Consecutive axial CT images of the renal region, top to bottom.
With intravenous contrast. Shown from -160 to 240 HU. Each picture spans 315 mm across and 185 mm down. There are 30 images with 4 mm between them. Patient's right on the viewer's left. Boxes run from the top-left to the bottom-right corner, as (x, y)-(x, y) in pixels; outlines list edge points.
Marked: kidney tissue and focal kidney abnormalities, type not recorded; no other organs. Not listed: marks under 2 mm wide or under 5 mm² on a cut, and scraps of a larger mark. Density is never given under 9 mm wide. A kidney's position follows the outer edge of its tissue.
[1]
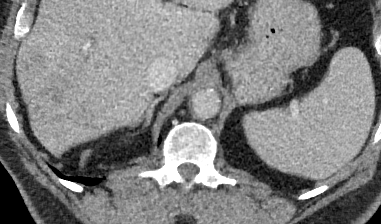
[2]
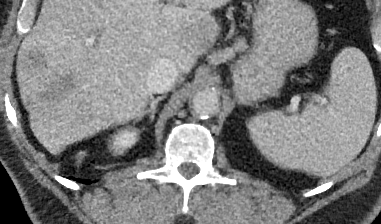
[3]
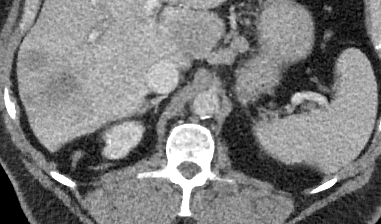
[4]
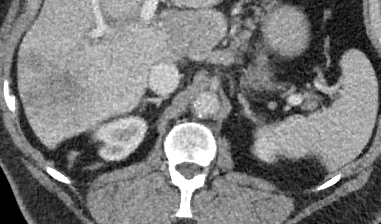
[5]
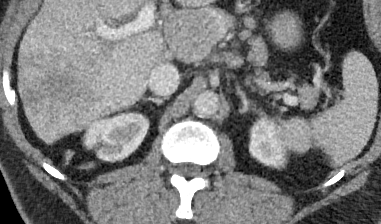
Right kidney: first seen on image 2. Left kidney: first seen on image 4. Image 4: right kidney (91, 116)-(148, 163) and left kidney (252, 130)-(278, 165). No focal abnormality is marked on images 1 to 5.
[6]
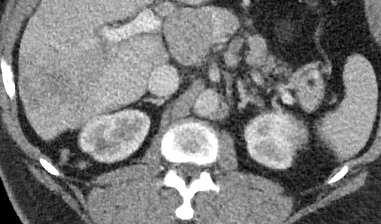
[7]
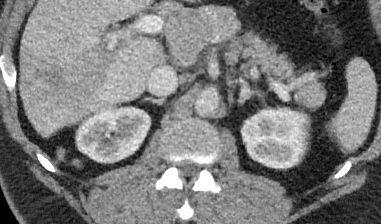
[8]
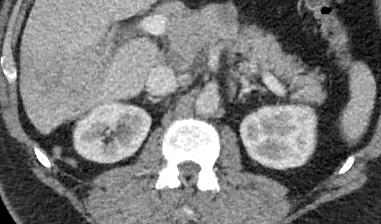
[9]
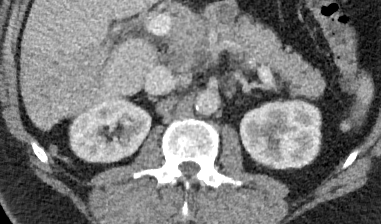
On image 8, right kidney (71, 102)-(153, 165) and left kidney (238, 104)-(319, 172).
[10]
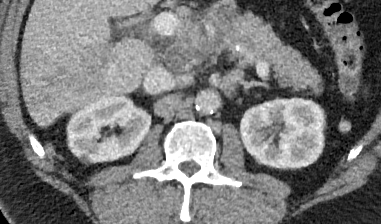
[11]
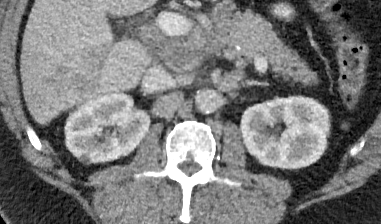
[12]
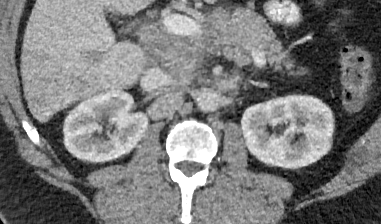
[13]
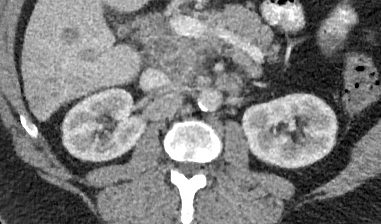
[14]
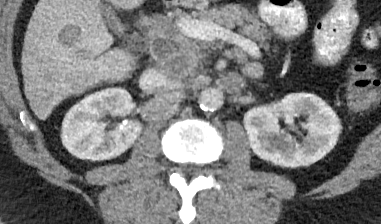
Image 11: right kidney outline (119, 92) (127, 95) (132, 99) (133, 106) (136, 111) (143, 111) (149, 116) (150, 125) (144, 138) (130, 154) (123, 155) (120, 158) (113, 161) (90, 163) (91, 160) (87, 154) (83, 154) (79, 158) (69, 150) (65, 140) (65, 128) (68, 119) (78, 108) (88, 101) (101, 96) (106, 96) and left kidney (239, 94)-(333, 171). 9 x 8 mm focal abnormality of the right kidney, posterolateral part, at the junction of the middle third and upper third, seen from image 10 to 11; on image 11 it is at (79, 153)-(92, 165). A focal abnormality on the left continues beyond image 14.
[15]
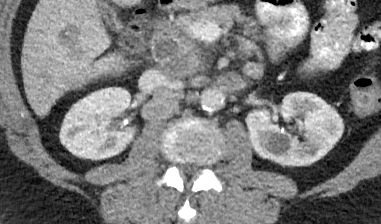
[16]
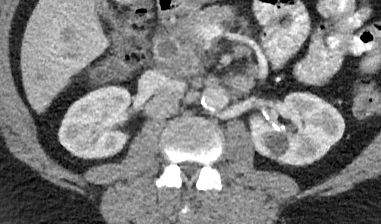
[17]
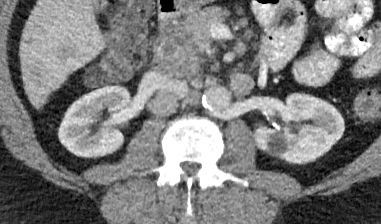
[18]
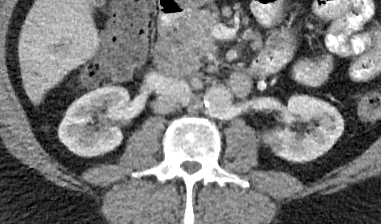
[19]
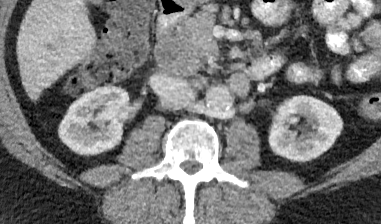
On image 18, right kidney (56, 84)-(131, 158) and left kidney outline (294, 95) (315, 97) (318, 100) (327, 102) (335, 108) (337, 108) (344, 119) (343, 135) (335, 143) (335, 145) (322, 157) (312, 161) (307, 161) (306, 163) (294, 163) (293, 161) (289, 161) (280, 157) (276, 154) (280, 149) (280, 144) (278, 142) (273, 142) (271, 144) (267, 144) (263, 137) (264, 132) (275, 130) (291, 130) (292, 132) (297, 132) (300, 135) (303, 135) (308, 134) (309, 132) (315, 130) (318, 127) (317, 122) (313, 119) (302, 119) (296, 115) (289, 115) (288, 101). Focal abnormality of the left kidney, posteromedial middle third, 21 x 19 mm, seen from image 14 to 18; on image 16 it is at (264, 132)-(289, 159); about 15 HU inside, hypodense to the adjacent parenchyma (140 HU).
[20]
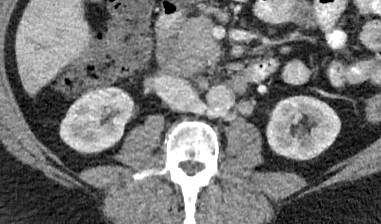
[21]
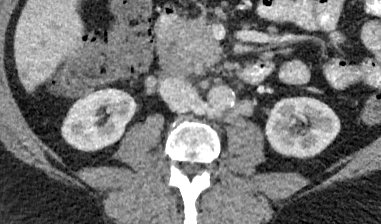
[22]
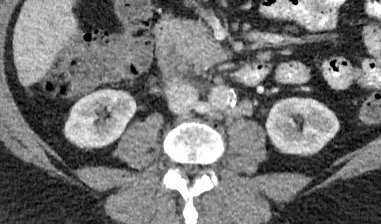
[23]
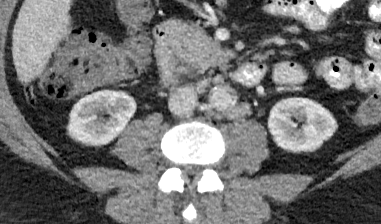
On image 23, right kidney (66, 88)-(139, 147) and left kidney (267, 96)-(340, 155). No focal abnormality is marked on images 20 to 23.
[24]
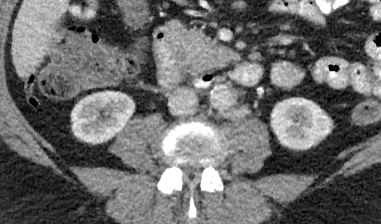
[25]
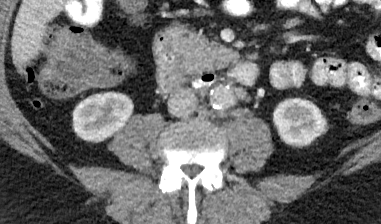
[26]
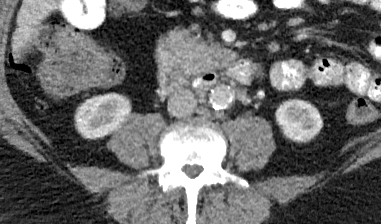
On image 26, right kidney (75, 92)-(132, 141) and left kidney (274, 98)-(325, 144). No focal abnormality is marked on images 24 to 26.
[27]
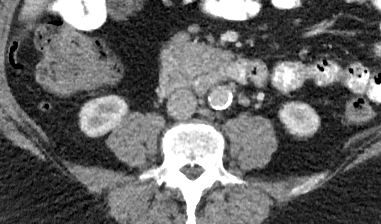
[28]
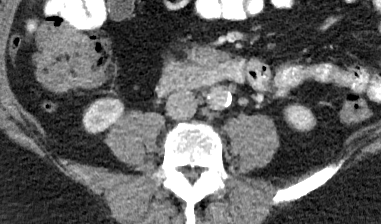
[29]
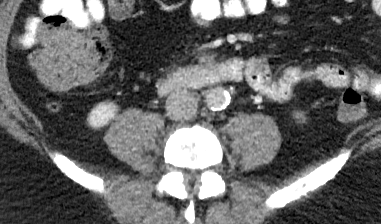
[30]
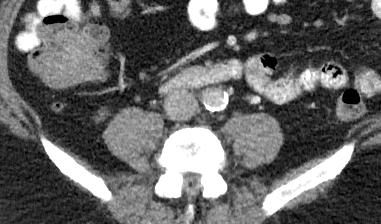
Images 27 to 30: no focal abnormality recorded. Left kidney: last seen on image 29. Right kidney: last seen on image 29.
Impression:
Right kidney: about 12 cm long, about 210 mL of kidney tissue, one marked focal abnormality.
Left kidney: about 11 cm long, about 210 mL of kidney tissue, one marked focal abnormality.